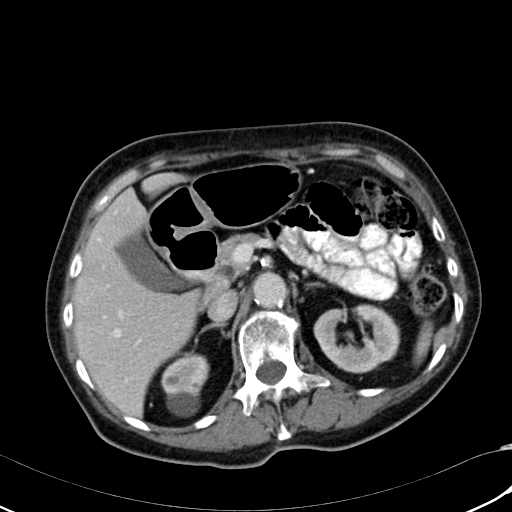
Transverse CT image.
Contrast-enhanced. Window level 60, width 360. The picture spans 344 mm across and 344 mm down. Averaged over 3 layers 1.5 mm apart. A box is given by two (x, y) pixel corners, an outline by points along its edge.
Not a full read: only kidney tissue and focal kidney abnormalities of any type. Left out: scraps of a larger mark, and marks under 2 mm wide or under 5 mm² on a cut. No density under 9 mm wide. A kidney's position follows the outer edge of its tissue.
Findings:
The right renal parenchyma is at (159, 354)-(210, 398), at the level of its upper pole. Left kidney (312, 305)-(401, 374).
- 23 x 18 mm focal lesion of the right kidney, posterior part, outline (180, 392) (190, 393) (195, 396) (200, 395) (201, 397) (199, 409) (194, 415) (190, 417) (178, 416) (171, 412) (167, 407) (168, 396) (169, 395) (174, 395); mean about 10 HU, close to water in density.
- 8 x 6 mm focal lesion of the right kidney, lateral part, at (166, 376)-(179, 386).
- Right renal focal lesion, at (193, 383)-(201, 389); smaller than 5 mm in this plane.